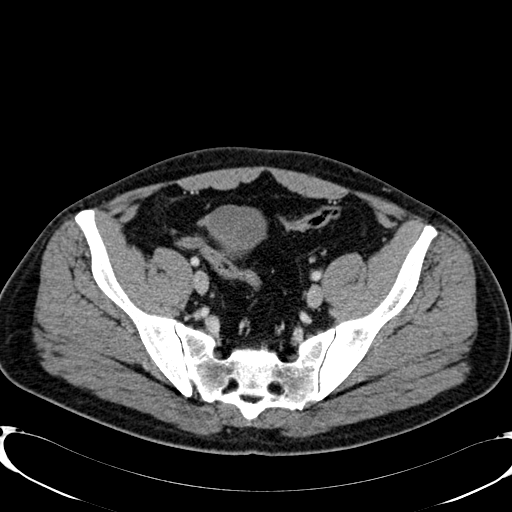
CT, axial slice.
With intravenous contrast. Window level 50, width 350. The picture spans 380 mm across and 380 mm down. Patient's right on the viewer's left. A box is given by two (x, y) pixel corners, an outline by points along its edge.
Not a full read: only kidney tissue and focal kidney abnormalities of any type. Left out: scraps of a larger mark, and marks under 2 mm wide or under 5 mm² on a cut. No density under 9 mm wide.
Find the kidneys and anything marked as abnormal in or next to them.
No kidney is on this slice, which lies about 15 cm below the level of the kidneys.